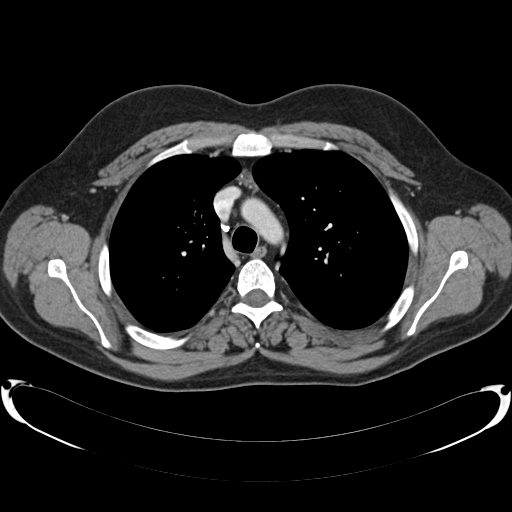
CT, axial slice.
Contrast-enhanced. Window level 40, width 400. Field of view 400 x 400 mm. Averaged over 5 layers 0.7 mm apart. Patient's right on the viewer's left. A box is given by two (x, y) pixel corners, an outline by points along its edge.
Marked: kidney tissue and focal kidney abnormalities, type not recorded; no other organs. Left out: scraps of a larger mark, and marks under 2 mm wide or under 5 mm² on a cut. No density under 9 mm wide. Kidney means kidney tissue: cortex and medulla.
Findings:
This slice is roughly 21 cm above the level of the kidneys and shows no kidney.